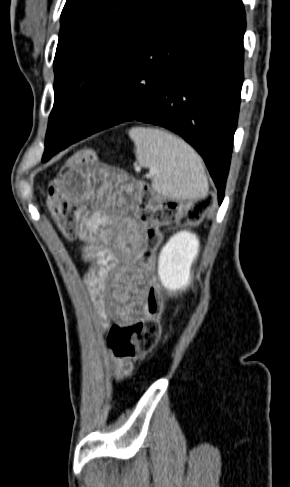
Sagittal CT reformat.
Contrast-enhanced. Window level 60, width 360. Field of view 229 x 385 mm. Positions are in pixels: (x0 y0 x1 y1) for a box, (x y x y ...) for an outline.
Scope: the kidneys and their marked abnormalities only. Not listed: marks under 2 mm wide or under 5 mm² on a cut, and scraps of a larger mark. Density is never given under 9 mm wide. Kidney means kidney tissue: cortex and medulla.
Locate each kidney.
Left kidney (156 229 200 294).
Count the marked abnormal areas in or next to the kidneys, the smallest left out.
None to list on this cut.